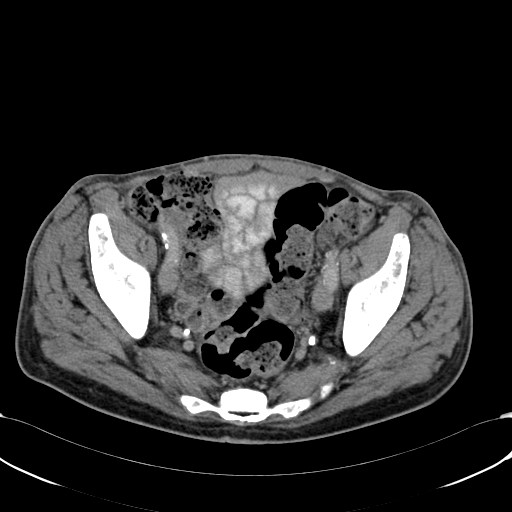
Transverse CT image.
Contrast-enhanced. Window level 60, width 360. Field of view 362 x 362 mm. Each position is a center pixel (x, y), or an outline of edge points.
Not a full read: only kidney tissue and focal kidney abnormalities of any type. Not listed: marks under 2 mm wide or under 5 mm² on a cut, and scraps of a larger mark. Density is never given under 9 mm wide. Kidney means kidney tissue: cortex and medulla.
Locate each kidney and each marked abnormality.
The slice lies below the level of the kidneys, by roughly 11 cm; no kidney tissue is cut.